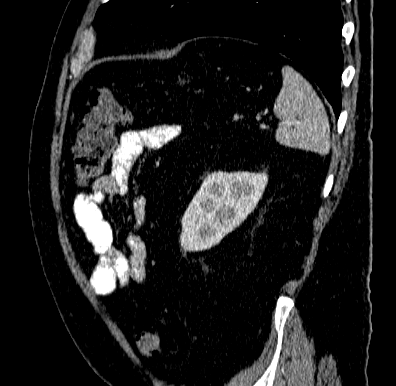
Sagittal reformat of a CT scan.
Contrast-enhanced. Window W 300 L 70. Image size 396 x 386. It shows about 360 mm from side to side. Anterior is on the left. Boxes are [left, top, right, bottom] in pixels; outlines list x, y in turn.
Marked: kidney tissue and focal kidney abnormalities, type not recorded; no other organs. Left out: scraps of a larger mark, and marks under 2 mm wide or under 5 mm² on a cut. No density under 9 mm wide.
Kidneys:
Left kidney tissue: outline [218, 171, 225, 171, 227, 173, 230, 173, 232, 171, 266, 173, 269, 181, 264, 187, 262, 194, 258, 200, 257, 206, 253, 209, 254, 211, 239, 225, 237, 229, 234, 229, 219, 244, 211, 249, 199, 252, 185, 252, 181, 244, 180, 234, 183, 216, 186, 208, 192, 202, 192, 198, 199, 189, 203, 180, 212, 173, 216, 173].
No focal abnormality is marked in the left kidney on this image.